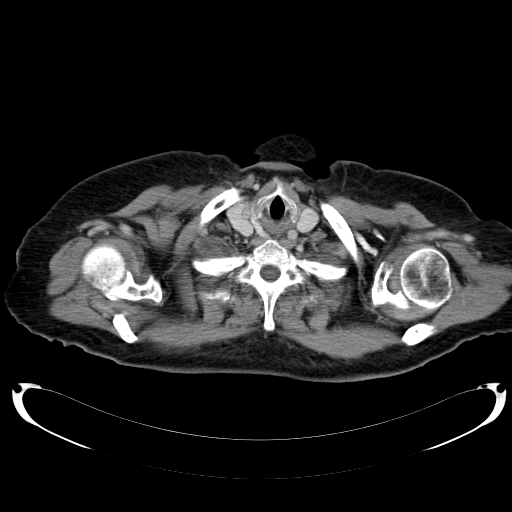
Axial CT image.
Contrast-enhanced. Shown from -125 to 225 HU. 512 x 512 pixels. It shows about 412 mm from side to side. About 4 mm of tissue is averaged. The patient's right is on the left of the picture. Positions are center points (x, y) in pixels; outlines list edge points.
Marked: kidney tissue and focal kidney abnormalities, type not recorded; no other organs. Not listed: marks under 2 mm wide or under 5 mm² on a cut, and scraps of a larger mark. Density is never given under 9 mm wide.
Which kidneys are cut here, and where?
The slice lies above the level of the kidneys, by roughly 25 cm; no kidney tissue is cut.
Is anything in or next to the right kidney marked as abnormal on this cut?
No.
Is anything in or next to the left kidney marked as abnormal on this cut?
No.